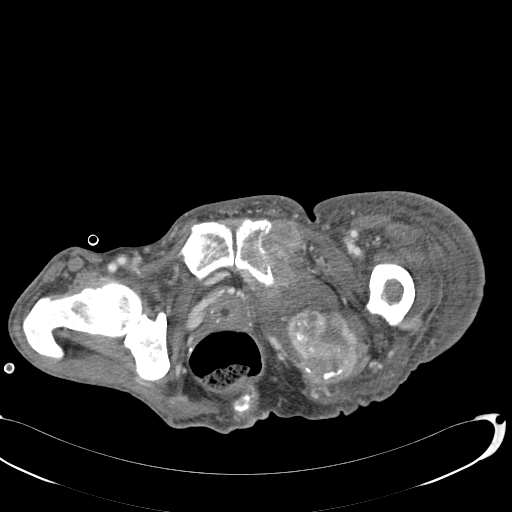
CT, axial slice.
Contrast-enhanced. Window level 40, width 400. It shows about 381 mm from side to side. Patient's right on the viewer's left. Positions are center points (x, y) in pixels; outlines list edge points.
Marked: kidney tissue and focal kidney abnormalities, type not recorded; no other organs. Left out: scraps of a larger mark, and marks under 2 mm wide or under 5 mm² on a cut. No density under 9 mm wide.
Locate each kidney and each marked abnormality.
This slice is about 15 cm below the level of the kidney and shows no kidney.